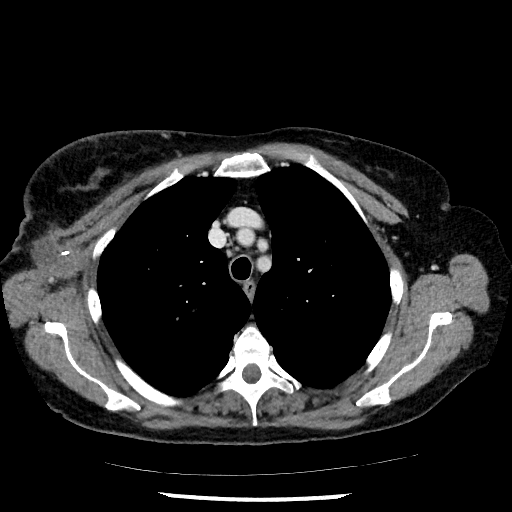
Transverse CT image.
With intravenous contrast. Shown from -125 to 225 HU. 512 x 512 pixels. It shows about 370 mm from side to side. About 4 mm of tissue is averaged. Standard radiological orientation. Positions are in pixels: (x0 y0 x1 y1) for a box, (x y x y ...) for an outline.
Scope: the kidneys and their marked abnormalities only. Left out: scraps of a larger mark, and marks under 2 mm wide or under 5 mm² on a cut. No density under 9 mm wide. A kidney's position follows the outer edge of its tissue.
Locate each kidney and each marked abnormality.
This slice is roughly 21 cm above the level of the kidneys and shows no kidney.